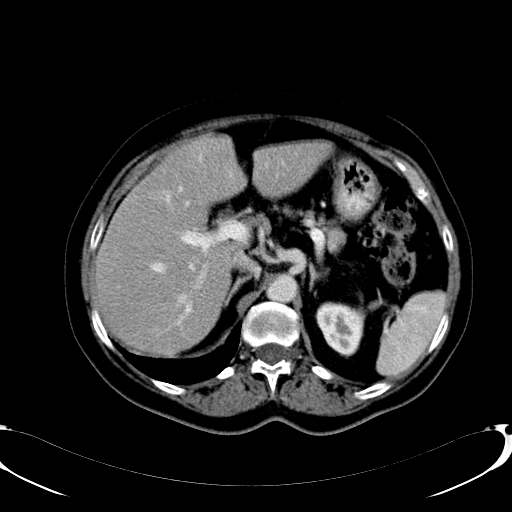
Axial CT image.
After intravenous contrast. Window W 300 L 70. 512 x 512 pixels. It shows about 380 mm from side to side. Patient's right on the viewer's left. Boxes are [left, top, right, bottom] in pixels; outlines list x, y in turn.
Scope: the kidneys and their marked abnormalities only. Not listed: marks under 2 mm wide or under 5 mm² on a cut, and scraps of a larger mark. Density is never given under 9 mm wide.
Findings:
No right kidney on this image. Left kidney tissue: [315, 301, 366, 358], cut through its upper pole.
No focal abnormality is marked in the left kidney on this image.